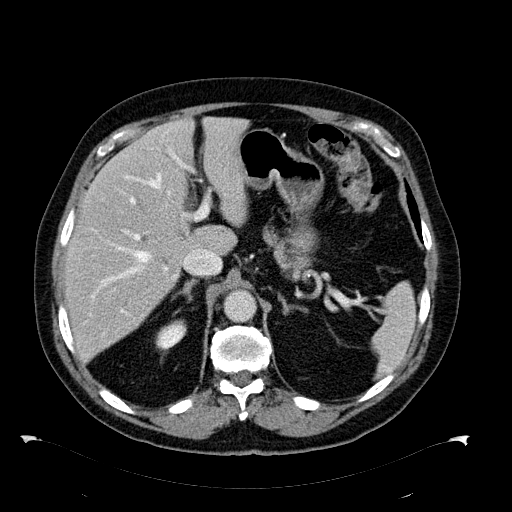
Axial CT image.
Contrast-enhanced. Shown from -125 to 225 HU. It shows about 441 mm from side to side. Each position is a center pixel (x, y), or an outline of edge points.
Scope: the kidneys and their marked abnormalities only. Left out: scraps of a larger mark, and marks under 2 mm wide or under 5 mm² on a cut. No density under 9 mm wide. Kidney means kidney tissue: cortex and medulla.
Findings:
Right kidney tissue: outline (175, 322) (183, 322) (183, 324) (186, 326) (185, 334) (183, 335) (183, 337) (175, 345) (166, 349) (159, 347) (157, 345) (158, 333) (164, 327), at the level of its upper pole. This cut lies at the very end of the left kidney.
The right kidney shows no marked abnormality here.